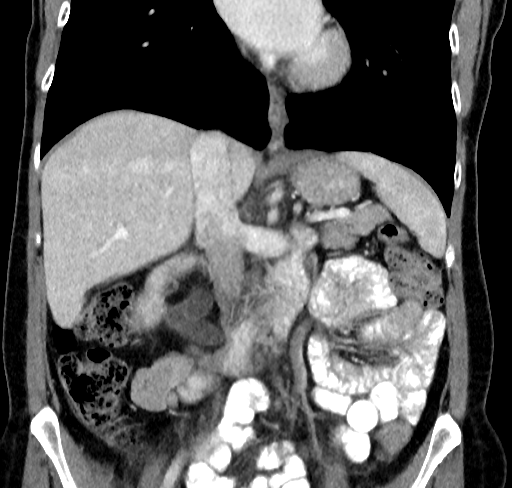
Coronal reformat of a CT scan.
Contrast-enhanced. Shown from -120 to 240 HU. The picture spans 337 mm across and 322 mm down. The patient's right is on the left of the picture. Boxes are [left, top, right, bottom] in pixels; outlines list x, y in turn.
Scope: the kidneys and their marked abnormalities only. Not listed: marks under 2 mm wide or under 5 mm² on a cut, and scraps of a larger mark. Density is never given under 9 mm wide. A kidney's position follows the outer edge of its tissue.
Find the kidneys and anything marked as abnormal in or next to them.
Right kidney tissue: [132, 293, 166, 329]. The left kidney is not seen on this cut.
No focal abnormality is marked in the right kidney on this image.